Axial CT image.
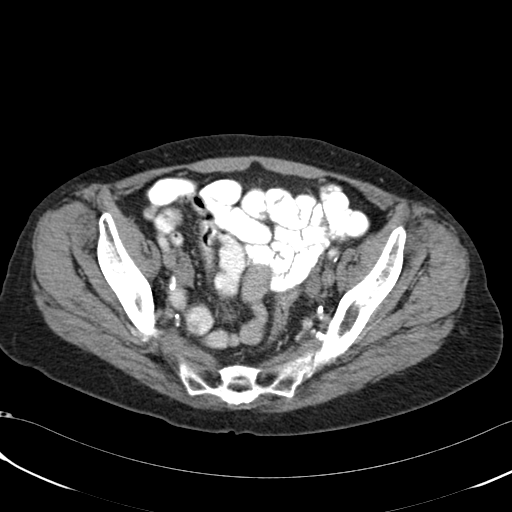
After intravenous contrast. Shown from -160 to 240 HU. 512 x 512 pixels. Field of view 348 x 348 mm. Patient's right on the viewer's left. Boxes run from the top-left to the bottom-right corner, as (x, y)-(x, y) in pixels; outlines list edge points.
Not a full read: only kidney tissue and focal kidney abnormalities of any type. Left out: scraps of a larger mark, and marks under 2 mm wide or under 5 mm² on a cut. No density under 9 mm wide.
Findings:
The slice lies below the level of the kidneys, by about 10 cm; no kidney tissue is cut.